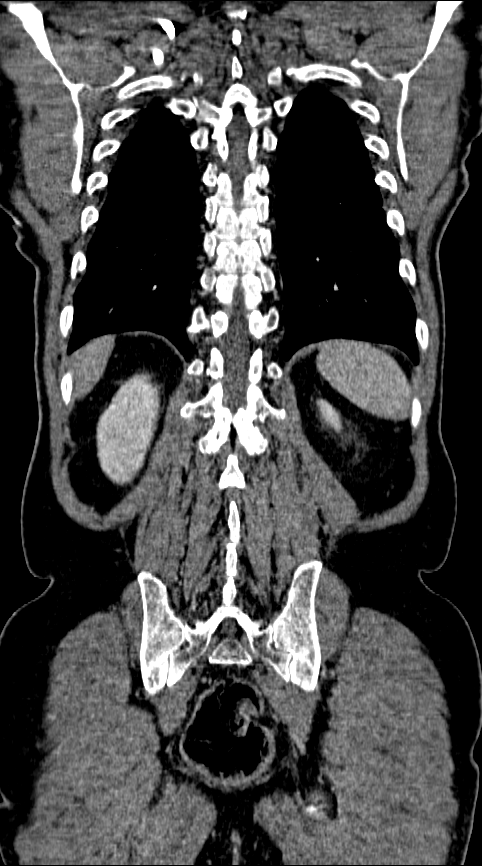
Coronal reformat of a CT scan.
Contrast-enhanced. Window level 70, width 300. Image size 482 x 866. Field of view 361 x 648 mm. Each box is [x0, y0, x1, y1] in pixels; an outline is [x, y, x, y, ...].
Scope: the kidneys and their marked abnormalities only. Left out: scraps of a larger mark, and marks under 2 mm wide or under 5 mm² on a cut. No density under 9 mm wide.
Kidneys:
Right kidney tissue: [94, 373, 162, 485]. The left renal parenchyma is at [316, 399, 342, 433].
No lesion is recorded in either kidney on this cut.